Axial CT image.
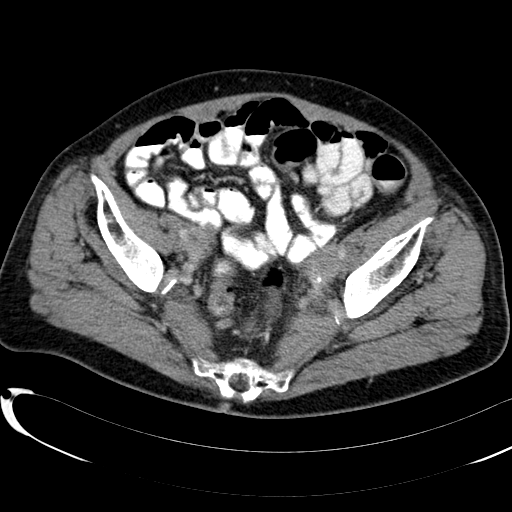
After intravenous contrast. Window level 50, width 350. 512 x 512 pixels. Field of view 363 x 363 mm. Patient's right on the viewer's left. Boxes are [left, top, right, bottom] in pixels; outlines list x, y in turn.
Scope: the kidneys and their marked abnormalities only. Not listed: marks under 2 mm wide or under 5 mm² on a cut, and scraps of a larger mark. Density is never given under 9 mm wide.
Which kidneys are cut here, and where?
No kidney is on this slice, which lies about 7 cm below the level of the kidneys.
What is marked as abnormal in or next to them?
None.